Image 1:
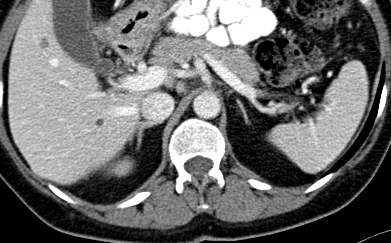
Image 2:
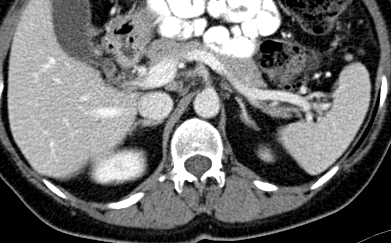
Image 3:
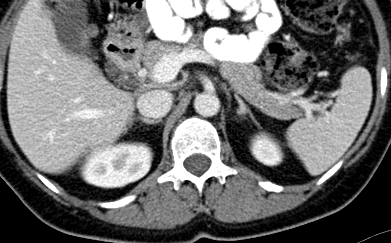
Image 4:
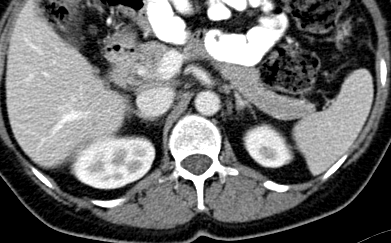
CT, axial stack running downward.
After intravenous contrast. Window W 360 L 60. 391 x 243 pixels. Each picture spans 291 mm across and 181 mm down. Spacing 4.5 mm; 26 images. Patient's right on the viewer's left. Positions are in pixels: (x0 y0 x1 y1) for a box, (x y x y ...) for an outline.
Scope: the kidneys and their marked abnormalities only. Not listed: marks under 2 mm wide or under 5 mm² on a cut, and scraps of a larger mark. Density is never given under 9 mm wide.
The right kidney comes into view on image 1. The left kidney comes into view on image 2. Image 2: right kidney (89 149 148 185) and left kidney (256 144 276 164). No focal abnormality is marked on images 1 to 4.
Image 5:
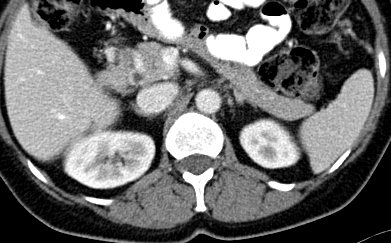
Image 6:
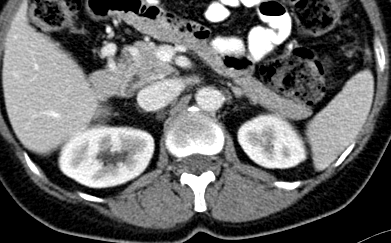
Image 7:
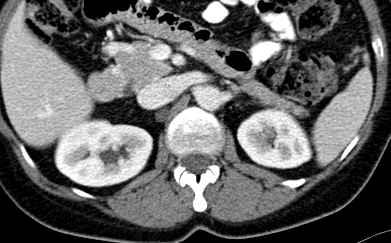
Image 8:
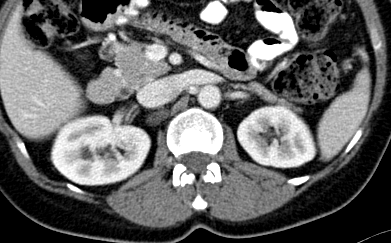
Image 7: right kidney (54 119 155 189) and left kidney (235 109 312 171). No focal abnormality is marked on images 5 to 8.
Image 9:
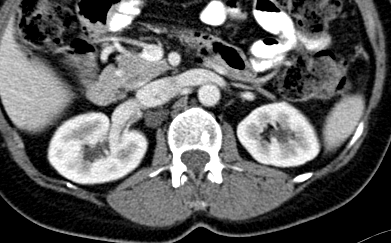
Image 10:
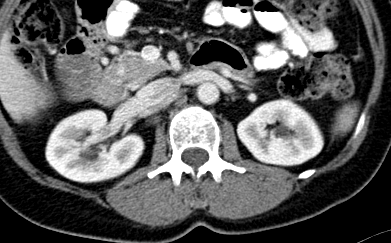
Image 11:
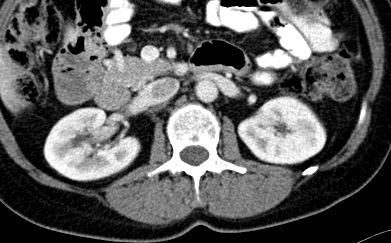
Image 11: right kidney (41 106 142 182) and left kidney (235 95 327 166). Images 9 to 11: no focal abnormality recorded.
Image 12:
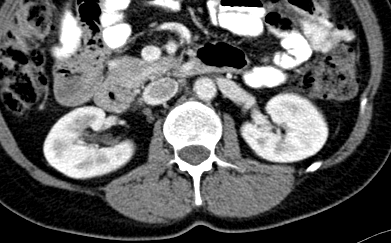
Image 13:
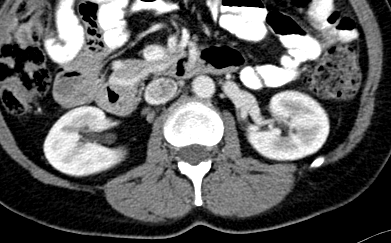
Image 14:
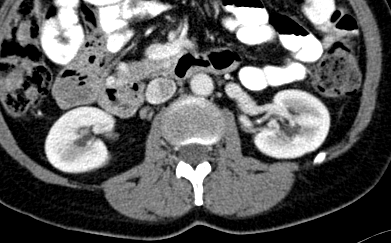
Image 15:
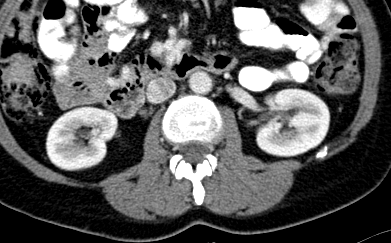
Image 15: right kidney (44 105 119 172) and left kidney (255 86 332 158). No focal abnormality is marked on images 12 to 15.
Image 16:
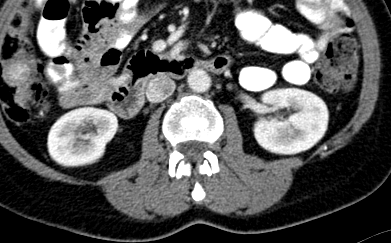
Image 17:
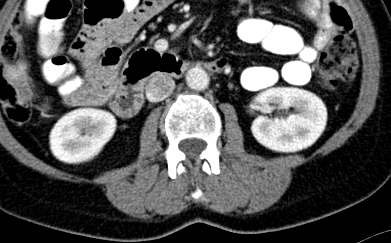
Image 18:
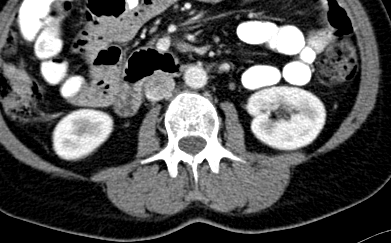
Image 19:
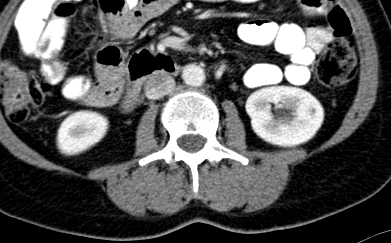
Image 16: right kidney (46 105 120 168) and left kidney (252 86 331 157). No focal abnormality is marked on images 16 to 19.
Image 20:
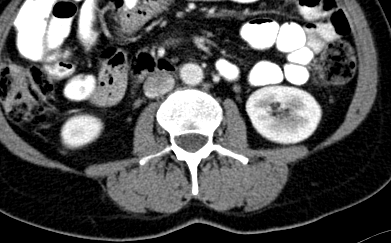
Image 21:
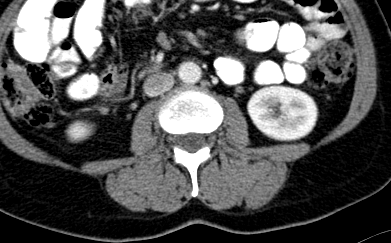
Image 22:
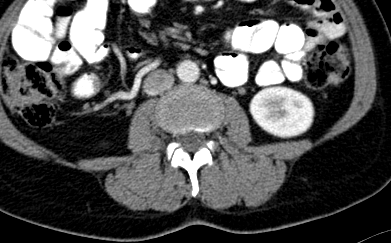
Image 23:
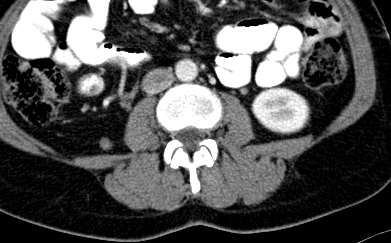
On image 21, right kidney (65 118 96 144) and left kidney (245 83 319 142). No focal abnormality is marked on images 20 to 23. The right kidney ends on image 21.
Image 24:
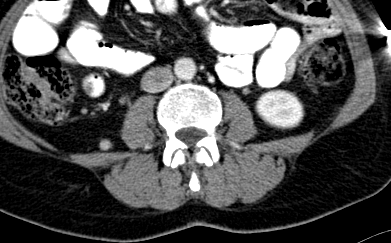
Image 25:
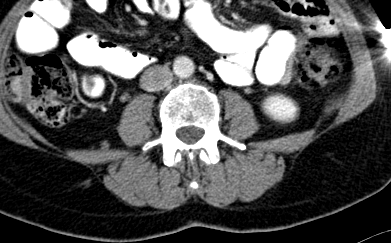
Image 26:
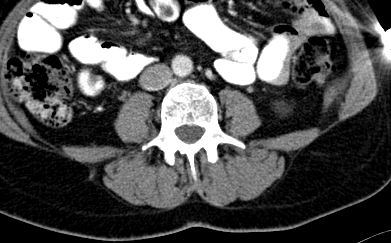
Images 24 to 26: no focal abnormality recorded. Left kidney: last seen on image 25.
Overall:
Right kidney: about 11 cm long, about 150 mL of kidney tissue, no marked focal abnormalities.
The left kidney measures about 11.5 cm from pole to pole (tissue volume about 160 mL), with no marked focal abnormalities.